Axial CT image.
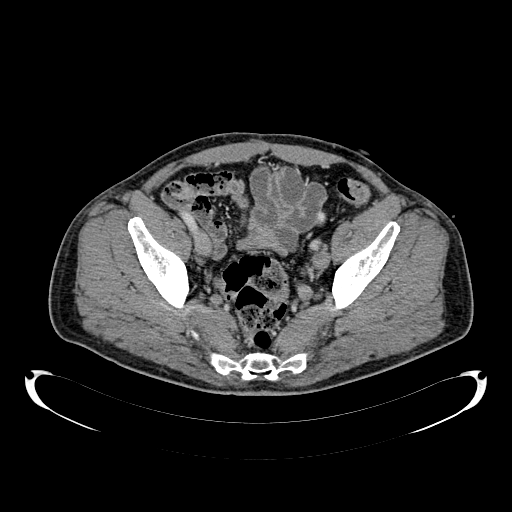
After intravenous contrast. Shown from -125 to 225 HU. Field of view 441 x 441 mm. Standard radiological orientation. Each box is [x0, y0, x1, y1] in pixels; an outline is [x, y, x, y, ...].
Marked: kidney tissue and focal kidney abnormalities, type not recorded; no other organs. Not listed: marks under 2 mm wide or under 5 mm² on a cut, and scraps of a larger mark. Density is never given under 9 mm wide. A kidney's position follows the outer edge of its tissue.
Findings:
No kidney is on this slice, which lies about 10 cm below the level of the kidneys.